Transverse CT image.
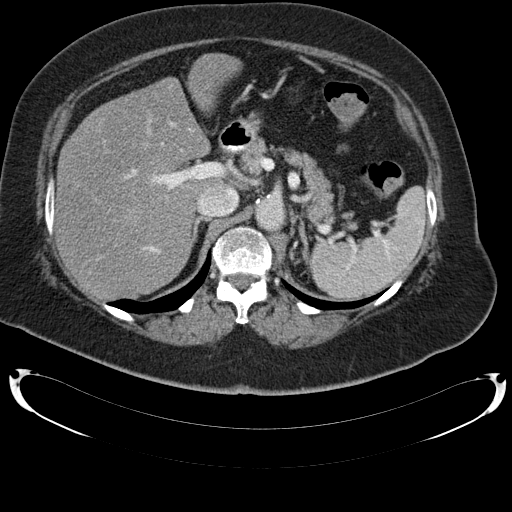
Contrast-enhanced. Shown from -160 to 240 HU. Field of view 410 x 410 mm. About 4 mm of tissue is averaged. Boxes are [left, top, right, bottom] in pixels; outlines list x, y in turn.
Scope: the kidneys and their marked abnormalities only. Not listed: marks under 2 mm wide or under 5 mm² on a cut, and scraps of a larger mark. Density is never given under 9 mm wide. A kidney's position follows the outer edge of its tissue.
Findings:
This slice is about 3 cm above the level of the kidney and shows no kidney.